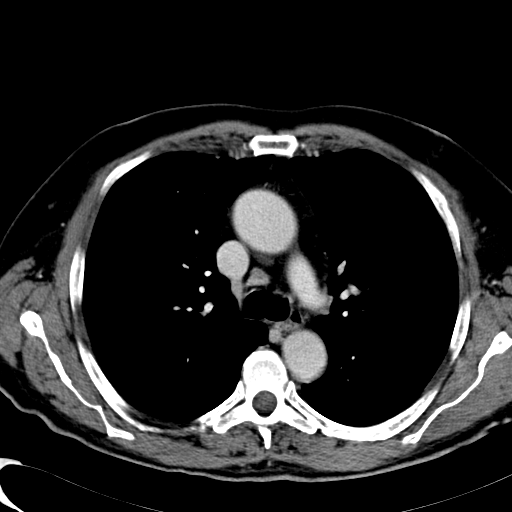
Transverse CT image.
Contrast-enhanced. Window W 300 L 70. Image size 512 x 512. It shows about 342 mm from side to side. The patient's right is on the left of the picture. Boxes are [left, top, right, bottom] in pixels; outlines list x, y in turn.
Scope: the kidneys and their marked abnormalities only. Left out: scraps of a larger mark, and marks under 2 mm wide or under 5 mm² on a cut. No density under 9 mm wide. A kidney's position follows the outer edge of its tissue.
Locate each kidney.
No kidney is on this slice, which lies about 18 cm above the level of the kidneys.
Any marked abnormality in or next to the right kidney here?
No.
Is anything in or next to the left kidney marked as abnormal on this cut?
No.